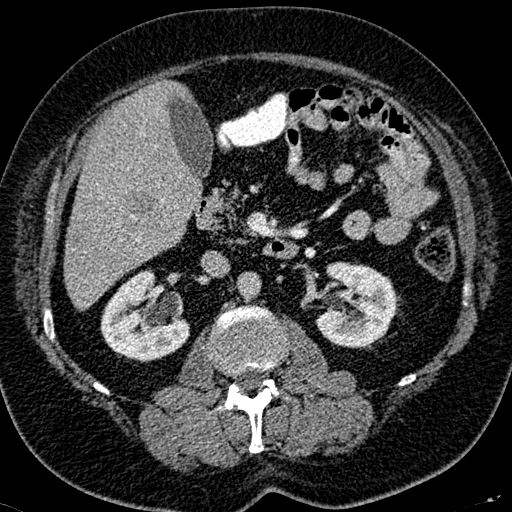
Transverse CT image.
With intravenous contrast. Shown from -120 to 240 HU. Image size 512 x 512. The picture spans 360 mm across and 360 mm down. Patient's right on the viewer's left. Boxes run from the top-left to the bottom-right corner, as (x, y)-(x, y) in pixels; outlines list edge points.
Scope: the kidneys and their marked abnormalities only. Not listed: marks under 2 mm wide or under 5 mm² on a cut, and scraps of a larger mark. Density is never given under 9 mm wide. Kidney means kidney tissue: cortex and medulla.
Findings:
Right kidney (99, 270)-(191, 363); the slice crosses its mid portion. Left kidney (315, 260)-(399, 349), at the level of its mid portion.
No focal abnormality is marked in either kidney on this image.